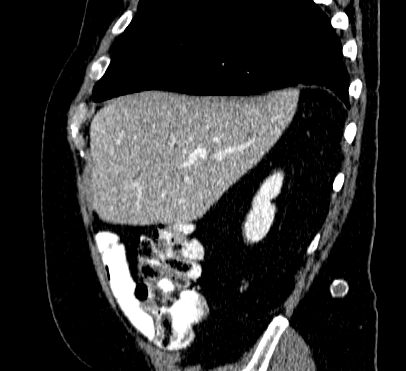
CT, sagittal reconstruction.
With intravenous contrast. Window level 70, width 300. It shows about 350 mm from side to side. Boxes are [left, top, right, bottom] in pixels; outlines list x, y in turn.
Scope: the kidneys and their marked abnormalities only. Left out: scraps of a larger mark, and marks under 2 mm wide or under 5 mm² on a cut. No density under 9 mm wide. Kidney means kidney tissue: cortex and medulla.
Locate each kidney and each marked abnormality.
Right kidney tissue: [242, 170, 285, 244].
The right kidney shows no marked focal lesion here.